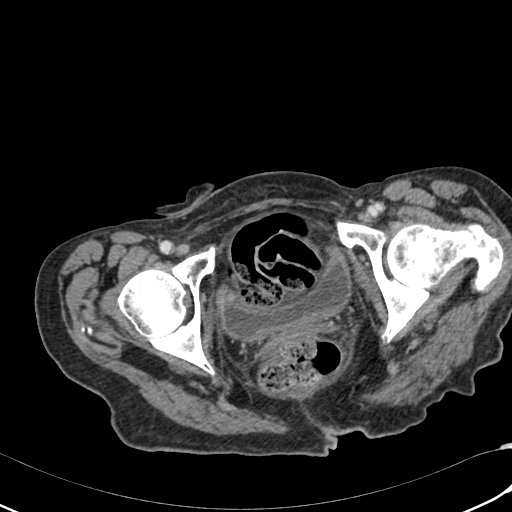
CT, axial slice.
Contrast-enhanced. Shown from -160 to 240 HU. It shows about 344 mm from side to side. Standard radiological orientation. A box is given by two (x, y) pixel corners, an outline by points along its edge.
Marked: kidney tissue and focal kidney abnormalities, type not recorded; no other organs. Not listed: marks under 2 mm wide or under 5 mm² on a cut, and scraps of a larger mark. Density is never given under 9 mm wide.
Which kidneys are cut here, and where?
The slice lies below the level of the kidneys, by roughly 17 cm; no kidney tissue is cut.
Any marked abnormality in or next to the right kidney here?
No.
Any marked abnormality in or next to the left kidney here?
No.